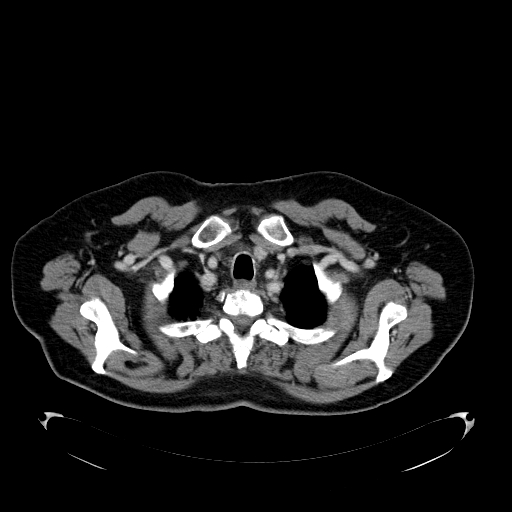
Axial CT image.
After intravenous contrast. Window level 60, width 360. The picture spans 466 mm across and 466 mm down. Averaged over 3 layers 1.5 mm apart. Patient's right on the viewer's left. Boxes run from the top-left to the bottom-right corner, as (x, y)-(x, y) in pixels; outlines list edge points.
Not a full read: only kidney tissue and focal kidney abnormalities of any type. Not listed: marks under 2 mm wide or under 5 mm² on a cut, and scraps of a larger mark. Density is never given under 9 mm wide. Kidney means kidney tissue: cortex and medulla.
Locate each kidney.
This slice is about 29 cm above the level of the kidneys and shows no kidney.
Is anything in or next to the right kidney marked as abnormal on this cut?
No.
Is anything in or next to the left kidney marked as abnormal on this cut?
No.